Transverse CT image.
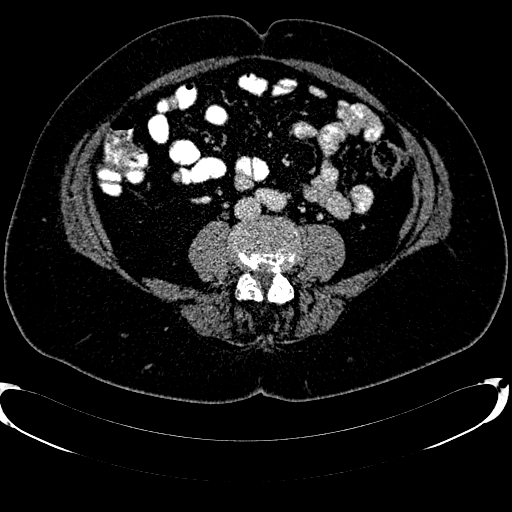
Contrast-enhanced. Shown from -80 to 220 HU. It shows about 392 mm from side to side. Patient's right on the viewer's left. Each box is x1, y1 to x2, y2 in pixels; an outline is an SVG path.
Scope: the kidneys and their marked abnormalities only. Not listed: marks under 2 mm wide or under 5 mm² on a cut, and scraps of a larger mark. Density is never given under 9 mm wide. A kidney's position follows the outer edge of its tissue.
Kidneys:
The slice lies below the level of the kidneys, by less than 3 cm; no kidney tissue is cut.